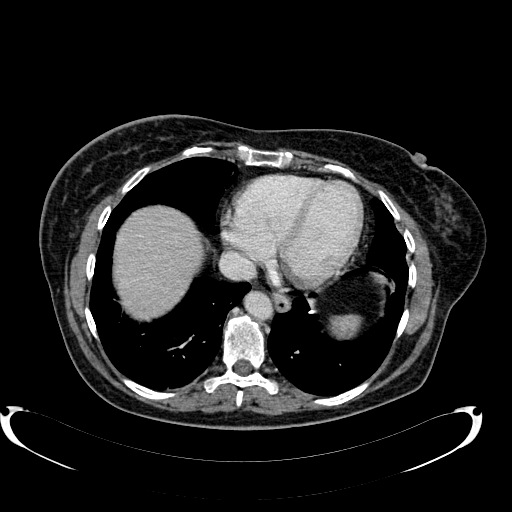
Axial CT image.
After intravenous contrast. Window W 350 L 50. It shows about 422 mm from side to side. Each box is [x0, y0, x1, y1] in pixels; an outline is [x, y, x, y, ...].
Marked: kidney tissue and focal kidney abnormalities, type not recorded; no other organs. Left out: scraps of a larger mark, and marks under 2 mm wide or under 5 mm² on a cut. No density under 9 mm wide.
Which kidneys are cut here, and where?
This slice is roughly 6 cm above the level of the kidneys and shows no kidney.
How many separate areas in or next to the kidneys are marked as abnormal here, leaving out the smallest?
None.